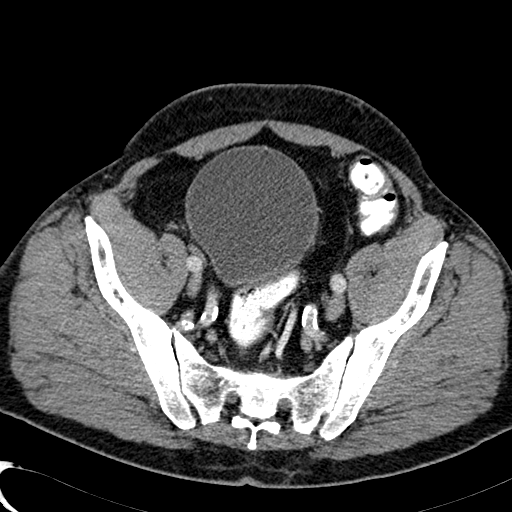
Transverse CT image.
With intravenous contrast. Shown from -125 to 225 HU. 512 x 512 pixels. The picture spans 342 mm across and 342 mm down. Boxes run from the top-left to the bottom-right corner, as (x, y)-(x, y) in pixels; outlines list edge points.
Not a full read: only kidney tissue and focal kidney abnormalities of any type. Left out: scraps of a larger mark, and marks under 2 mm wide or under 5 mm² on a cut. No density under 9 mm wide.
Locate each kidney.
The slice lies below the level of the kidneys, by about 9 cm; no kidney tissue is cut.
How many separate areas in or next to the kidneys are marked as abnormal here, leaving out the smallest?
None.